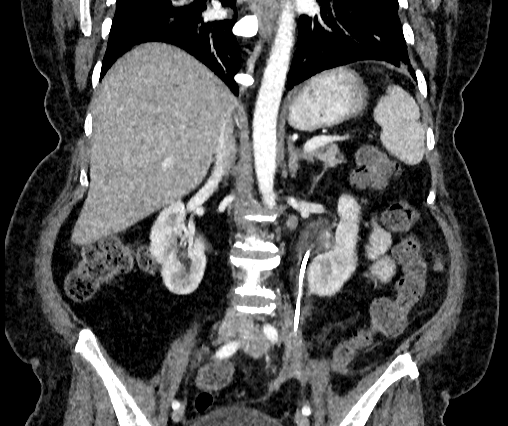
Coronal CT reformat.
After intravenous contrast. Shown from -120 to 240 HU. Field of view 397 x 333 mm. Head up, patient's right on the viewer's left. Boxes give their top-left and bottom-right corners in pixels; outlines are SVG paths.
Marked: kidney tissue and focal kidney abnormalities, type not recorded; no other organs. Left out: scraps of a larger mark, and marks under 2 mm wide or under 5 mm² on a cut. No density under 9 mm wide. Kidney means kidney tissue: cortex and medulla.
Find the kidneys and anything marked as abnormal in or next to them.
Right kidney tissue: x1=148 y1=199 x2=208 y2=297. The left renal parenchyma is at x1=306 y1=194 x2=362 y2=299.
No focal abnormality is recorded in either kidney on this cut.